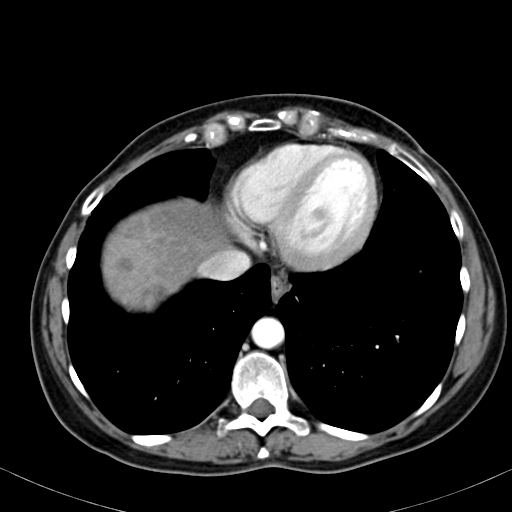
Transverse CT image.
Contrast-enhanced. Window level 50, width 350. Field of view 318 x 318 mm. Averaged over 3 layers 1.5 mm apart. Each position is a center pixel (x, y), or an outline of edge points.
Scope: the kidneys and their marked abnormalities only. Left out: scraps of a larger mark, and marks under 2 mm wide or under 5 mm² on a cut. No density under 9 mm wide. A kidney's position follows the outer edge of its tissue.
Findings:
The slice lies above the level of the kidneys, by about 6 cm; no kidney tissue is cut.